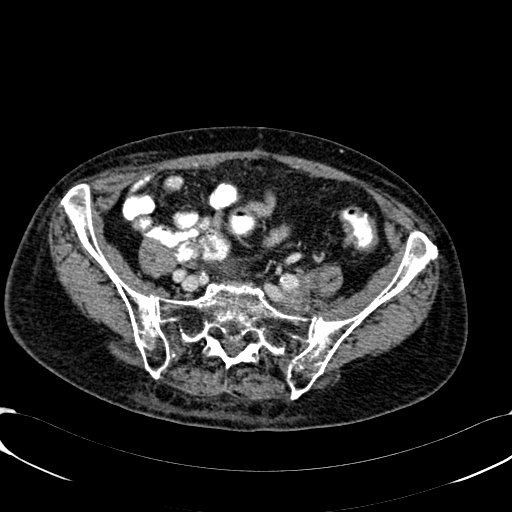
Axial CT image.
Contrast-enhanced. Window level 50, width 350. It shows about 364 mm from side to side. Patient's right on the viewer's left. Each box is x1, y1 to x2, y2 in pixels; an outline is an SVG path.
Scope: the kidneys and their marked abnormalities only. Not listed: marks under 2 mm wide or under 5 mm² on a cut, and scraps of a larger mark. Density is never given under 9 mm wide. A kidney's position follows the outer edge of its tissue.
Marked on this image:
No kidney is on this slice, which lies about 6 cm below the level of the kidneys.